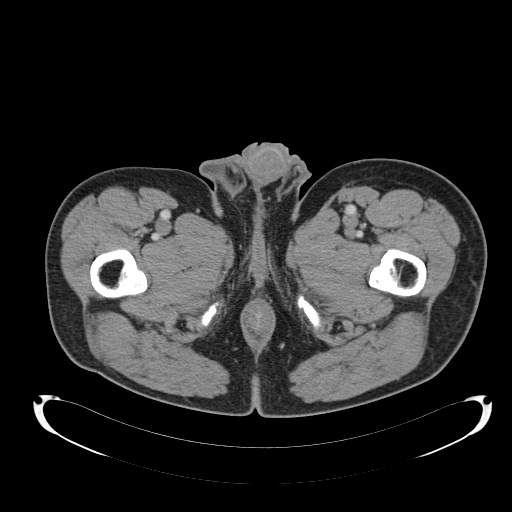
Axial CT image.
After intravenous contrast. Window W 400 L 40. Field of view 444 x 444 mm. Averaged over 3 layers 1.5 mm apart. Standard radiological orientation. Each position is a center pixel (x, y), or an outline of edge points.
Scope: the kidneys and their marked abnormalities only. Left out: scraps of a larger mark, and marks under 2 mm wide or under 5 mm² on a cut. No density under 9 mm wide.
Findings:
The slice lies below the level of the kidneys, by about 24 cm; no kidney tissue is cut.